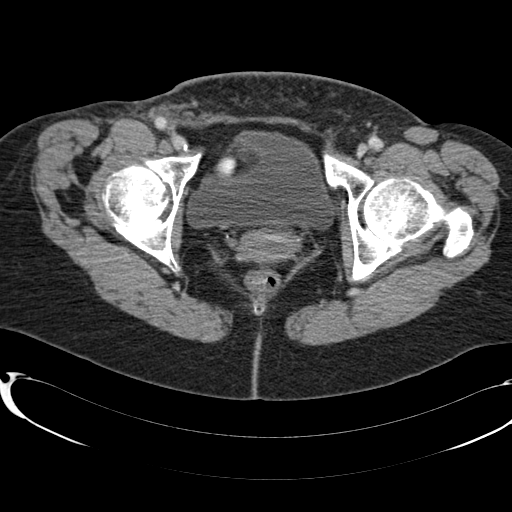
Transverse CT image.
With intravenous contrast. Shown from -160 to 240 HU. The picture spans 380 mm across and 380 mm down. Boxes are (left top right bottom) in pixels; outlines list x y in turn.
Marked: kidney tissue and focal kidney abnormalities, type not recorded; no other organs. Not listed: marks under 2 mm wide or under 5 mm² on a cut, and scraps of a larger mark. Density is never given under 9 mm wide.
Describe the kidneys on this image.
This slice is roughly 14 cm below the level of the kidneys and shows no kidney.